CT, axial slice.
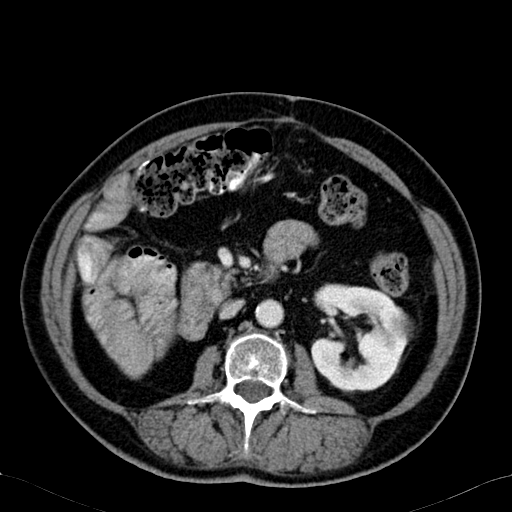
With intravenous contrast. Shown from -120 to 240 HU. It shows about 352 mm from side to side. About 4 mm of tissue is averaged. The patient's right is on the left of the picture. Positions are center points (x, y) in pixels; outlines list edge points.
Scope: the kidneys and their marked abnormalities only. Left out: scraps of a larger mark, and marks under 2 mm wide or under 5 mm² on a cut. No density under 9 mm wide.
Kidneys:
The right kidney is absent. Left kidney tissue: outline (326, 285) (359, 286) (374, 289) (388, 295) (396, 306) (407, 314) (403, 314) (403, 318) (397, 318) (394, 321) (394, 325) (397, 330) (407, 338) (407, 343) (401, 355) (400, 362) (392, 377) (378, 389) (340, 390) (330, 384) (320, 374) (313, 364) (312, 344) (316, 340) (326, 339) (330, 341) (340, 341) (343, 342) (345, 345) (345, 349) (340, 356) (342, 365) (344, 367) (355, 369) (362, 366) (365, 363) (365, 362) (363, 356) (359, 353) (359, 334) (362, 335) (367, 333) (371, 330) (372, 327) (372, 326) (367, 323) (368, 316) (365, 314) (350, 317) (346, 316) (347, 315) (341, 311) (341, 309) (335, 307) (318, 307) (315, 304) (315, 293) (320, 288), cut through its mid portion.
[{"finding": "focal lesion", "kidney": "left", "notes": "seen only at its margin on this cut", "location": "outline (396, 318) (407, 318) (414, 323) (414, 336) (413, 338) (409, 339) (400, 334) (397, 331) (394, 326) (394, 320)"}]